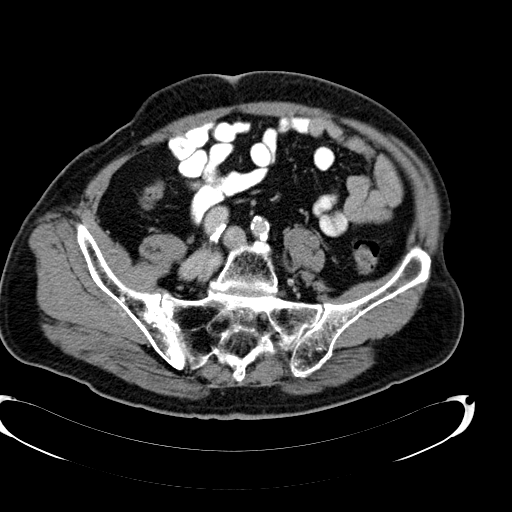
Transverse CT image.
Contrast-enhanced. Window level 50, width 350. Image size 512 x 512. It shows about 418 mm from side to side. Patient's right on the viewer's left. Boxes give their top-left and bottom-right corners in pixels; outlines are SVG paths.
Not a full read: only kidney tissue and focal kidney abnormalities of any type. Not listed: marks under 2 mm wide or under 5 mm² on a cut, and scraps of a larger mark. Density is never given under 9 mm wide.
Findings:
The slice lies below the level of the kidneys, by about 6 cm; no kidney tissue is cut.